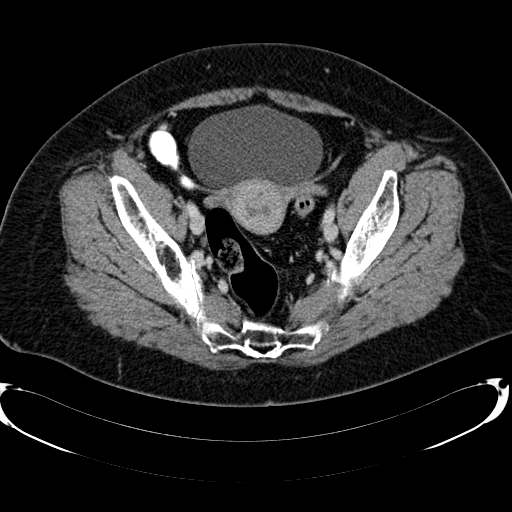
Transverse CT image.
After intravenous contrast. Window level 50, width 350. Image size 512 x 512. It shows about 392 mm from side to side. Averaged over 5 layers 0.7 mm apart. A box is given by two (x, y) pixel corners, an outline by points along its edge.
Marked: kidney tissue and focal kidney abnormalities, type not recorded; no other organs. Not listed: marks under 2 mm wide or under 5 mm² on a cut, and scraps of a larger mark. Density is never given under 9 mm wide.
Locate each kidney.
This slice is roughly 11 cm below the level of the kidneys and shows no kidney.
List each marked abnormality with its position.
None.